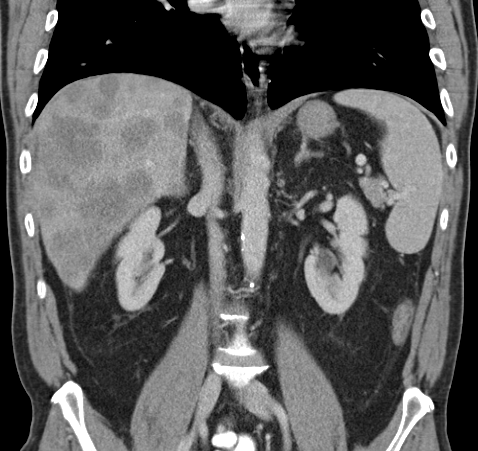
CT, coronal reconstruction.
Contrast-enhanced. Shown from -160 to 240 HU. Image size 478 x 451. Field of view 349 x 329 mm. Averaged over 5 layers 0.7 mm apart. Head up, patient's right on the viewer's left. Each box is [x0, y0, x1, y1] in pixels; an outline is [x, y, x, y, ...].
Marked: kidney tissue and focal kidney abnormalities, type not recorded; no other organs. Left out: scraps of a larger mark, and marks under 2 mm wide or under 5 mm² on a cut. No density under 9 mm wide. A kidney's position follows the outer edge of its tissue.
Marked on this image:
Right kidney tissue: outline [151, 208, 156, 208, 160, 213, 159, 223, 155, 232, 164, 246, 164, 255, 161, 261, 161, 262, 164, 265, 164, 275, 160, 281, 160, 284, 157, 287, 155, 294, 145, 307, 140, 311, 127, 311, 120, 304, 118, 296, 116, 272, 119, 260, 117, 257, 117, 249, 120, 241, 128, 233, 131, 224, 140, 215]. Left kidney tissue: outline [346, 196, 360, 204, 367, 218, 367, 232, 364, 237, 366, 242, 366, 252, 363, 259, 364, 277, 352, 305, 343, 315, 335, 315, 328, 314, 324, 311, 312, 295, 305, 277, 305, 260, 309, 255, 317, 255, 321, 262, 321, 267, 327, 273, 338, 276, 341, 275, 340, 254, 335, 246, 335, 242, 339, 235, 339, 231, 337, 224, 334, 221, 334, 215, 337, 209, 337, 203, 339, 199].
| Finding | Site and notes | Size | Density | Location |
|---|---|---|---|---|
| area marked in the renal sinus, left kidney | lesion or part of the collecting system, not told apart | - | - | [319, 251, 334, 264] |
No lesion is recorded in the right kidney on this cut.